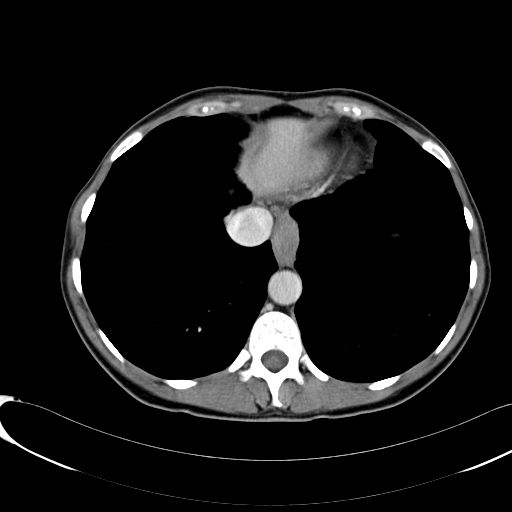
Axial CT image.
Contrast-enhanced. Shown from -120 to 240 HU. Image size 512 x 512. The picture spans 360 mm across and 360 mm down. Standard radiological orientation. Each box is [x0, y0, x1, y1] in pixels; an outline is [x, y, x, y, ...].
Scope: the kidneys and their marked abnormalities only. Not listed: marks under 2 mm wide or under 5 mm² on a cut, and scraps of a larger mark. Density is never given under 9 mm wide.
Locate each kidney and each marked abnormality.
The slice lies above the level of the kidneys, by less than 3 cm; no kidney tissue is cut.